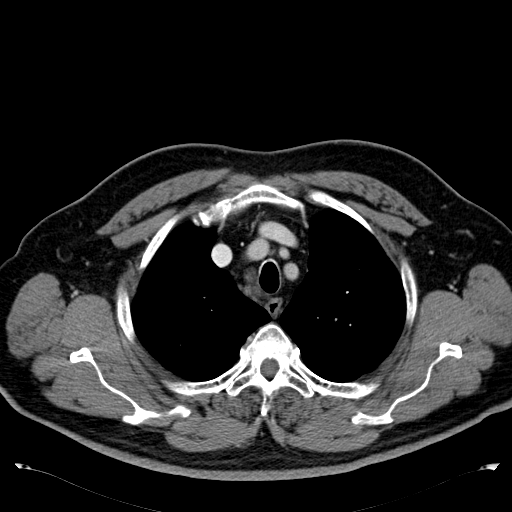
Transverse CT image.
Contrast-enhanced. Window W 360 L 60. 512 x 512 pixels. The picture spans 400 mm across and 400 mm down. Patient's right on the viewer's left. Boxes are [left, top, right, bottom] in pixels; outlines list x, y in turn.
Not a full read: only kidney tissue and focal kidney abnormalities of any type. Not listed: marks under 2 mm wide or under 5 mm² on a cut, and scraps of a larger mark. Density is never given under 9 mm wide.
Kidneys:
This slice is roughly 22 cm above the level of the kidneys and shows no kidney.